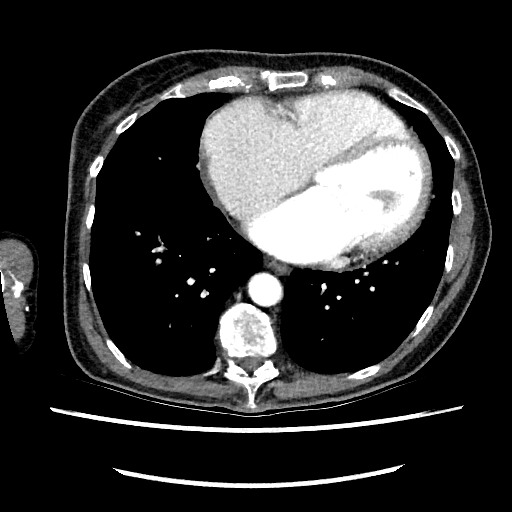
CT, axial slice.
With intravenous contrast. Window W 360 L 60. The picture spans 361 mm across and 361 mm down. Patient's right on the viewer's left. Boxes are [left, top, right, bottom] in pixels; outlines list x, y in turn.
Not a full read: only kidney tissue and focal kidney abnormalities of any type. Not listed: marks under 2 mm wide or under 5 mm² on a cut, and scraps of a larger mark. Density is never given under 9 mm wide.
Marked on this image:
This slice is about 4 cm above the level of the kidneys and shows no kidney.